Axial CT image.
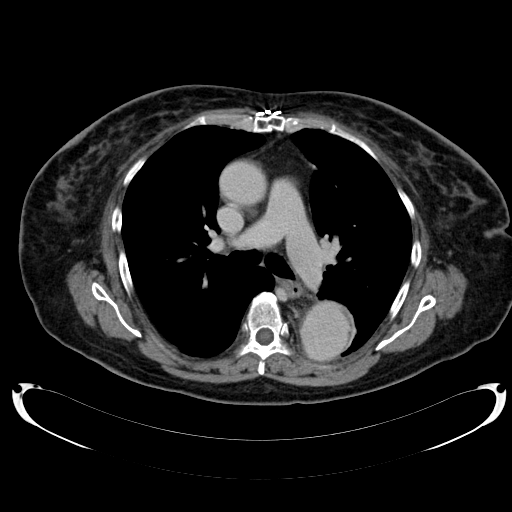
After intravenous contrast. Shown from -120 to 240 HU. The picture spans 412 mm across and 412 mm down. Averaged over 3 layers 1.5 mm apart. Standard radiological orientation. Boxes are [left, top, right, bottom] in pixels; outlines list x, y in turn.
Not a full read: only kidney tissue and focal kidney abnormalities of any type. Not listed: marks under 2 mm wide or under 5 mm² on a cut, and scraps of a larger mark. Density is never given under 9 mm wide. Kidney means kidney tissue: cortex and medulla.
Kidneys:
This slice is roughly 15 cm above the level of the kidneys and shows no kidney.